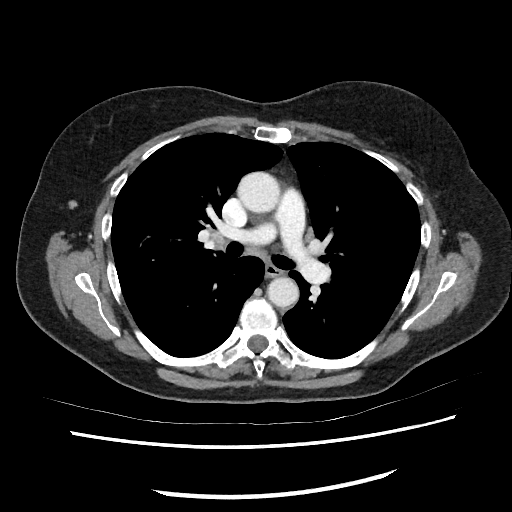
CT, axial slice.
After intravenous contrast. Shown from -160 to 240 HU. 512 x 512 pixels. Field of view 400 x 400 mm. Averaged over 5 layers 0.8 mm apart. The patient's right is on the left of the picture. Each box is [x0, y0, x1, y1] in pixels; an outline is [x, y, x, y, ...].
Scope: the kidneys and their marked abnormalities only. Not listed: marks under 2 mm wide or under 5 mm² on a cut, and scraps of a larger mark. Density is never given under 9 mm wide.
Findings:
No kidney is on this slice, which lies about 13 cm above the level of the kidneys.